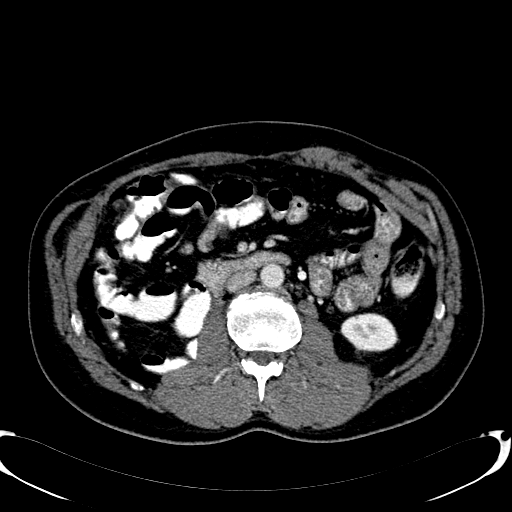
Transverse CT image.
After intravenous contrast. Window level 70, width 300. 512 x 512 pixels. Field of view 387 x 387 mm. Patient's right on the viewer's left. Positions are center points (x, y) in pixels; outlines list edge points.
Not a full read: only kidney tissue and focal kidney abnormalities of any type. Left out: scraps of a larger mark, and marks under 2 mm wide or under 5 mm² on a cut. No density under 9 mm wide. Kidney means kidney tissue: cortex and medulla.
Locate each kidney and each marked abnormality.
The right kidney is not seen on this cut. Left kidney tissue: outline (366, 314) (380, 315) (383, 318) (390, 321) (390, 323) (393, 325) (394, 330) (397, 333) (397, 341) (393, 347) (385, 349) (384, 351) (363, 351) (362, 349) (356, 348) (343, 335) (343, 333) (341, 332) (341, 327) (343, 326) (344, 321) (346, 321) (349, 318) (357, 319) (360, 315), at the level of its lower third.
Left renal abnormality, at center (356, 316); smaller than 5 mm in this plane.